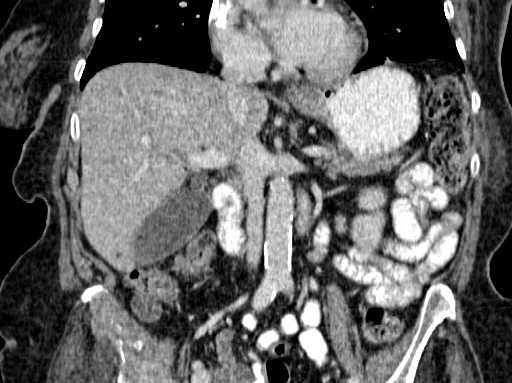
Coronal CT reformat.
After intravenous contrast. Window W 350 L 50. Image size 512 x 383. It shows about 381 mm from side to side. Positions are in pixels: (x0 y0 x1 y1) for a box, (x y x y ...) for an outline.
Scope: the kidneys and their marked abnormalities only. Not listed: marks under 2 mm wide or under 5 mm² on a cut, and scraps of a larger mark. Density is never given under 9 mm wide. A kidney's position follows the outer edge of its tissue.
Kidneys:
No right kidney on this image. Left kidney (349 185 387 252).